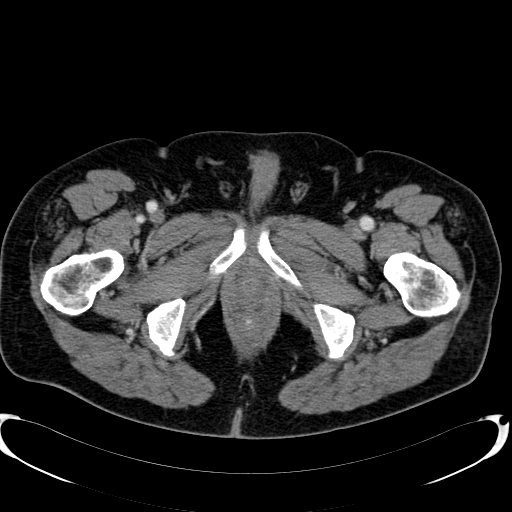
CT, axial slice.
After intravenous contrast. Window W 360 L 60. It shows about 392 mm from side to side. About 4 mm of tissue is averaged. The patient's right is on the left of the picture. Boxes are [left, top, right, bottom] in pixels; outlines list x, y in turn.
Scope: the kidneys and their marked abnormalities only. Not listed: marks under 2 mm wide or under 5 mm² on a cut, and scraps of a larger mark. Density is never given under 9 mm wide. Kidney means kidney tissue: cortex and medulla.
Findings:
No kidney is on this slice, which lies about 18 cm below the level of the kidneys.